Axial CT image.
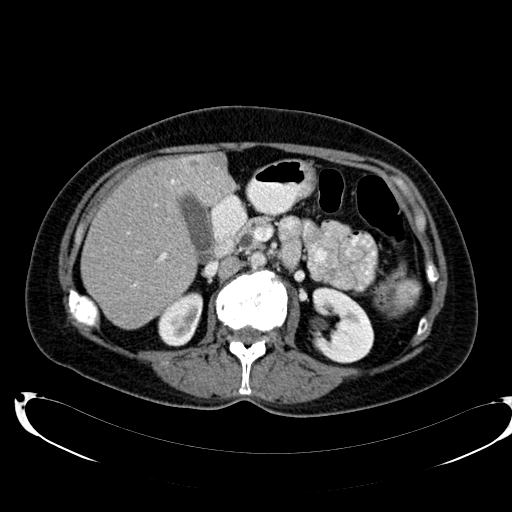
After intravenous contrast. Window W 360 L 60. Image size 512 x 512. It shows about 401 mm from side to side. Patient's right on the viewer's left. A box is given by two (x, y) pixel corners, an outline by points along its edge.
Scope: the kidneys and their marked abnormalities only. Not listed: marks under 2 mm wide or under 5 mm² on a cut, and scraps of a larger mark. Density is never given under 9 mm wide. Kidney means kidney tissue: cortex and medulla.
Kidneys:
Right kidney tissue: outline (189, 294) (201, 296) (203, 301) (201, 317) (199, 319) (199, 322) (193, 335) (188, 342) (181, 346) (170, 346) (160, 334) (161, 318) (163, 314) (175, 302), cut through its upper pole. Left kidney tissue: outline (320, 288) (335, 289) (336, 291) (344, 293) (353, 302) (355, 302) (361, 307) (368, 322) (370, 320) (370, 325) (373, 331) (373, 344) (370, 351) (357, 361) (348, 363) (335, 361) (323, 354) (317, 348) (315, 344) (316, 338) (324, 338) (327, 341) (330, 341) (341, 322) (341, 314) (339, 311) (329, 306) (317, 305) (315, 303) (314, 293) (319, 291) (315, 289), cut through its interpolar region.
No focal abnormality is marked in either kidney on this image.